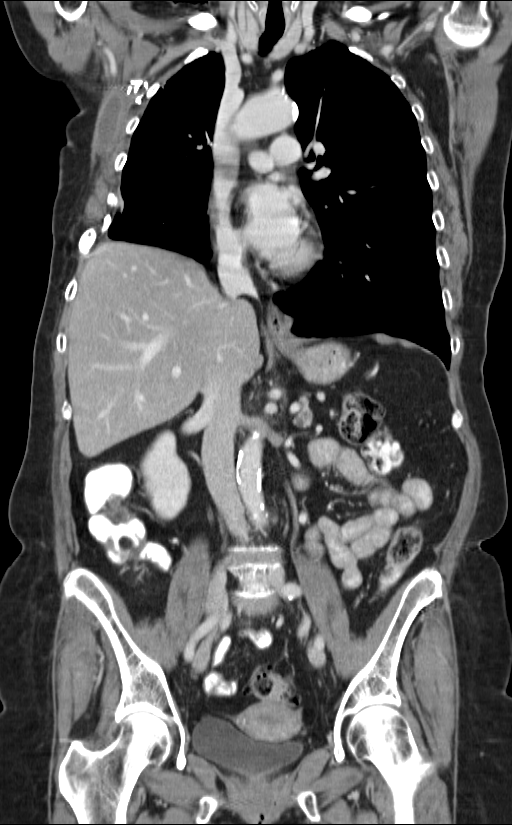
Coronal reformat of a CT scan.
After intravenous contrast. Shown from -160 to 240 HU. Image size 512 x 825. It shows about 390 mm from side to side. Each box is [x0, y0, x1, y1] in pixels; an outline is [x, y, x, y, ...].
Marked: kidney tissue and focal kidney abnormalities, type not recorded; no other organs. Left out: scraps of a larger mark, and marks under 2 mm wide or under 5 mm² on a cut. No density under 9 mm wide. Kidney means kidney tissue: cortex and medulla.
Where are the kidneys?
Right kidney tissue: outline [166, 432, 172, 433, 175, 438, 176, 452, 184, 463, 188, 471, 190, 480, 189, 492, 185, 505, 183, 509, 173, 519, 161, 518, 155, 511, 151, 498, 147, 492, 146, 484, 142, 473, 142, 462, 144, 457, 156, 439, 161, 434]. No left kidney on this image.
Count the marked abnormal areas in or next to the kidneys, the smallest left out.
None.
No focal abnormality is marked in the right kidney on this image.